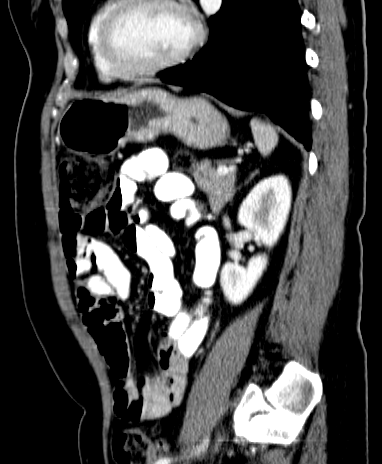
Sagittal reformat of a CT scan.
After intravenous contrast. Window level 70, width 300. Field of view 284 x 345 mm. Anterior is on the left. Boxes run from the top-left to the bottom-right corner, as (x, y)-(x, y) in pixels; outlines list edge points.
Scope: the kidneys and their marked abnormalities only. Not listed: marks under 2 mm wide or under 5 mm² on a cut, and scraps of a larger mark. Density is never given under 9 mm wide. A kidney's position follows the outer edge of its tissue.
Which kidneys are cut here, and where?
Left kidney tissue: in two parts, outline (258, 254) (263, 254) (267, 260) (265, 269) (260, 279) (244, 301) (240, 304) (231, 304) (224, 297) (221, 290) (220, 269) (226, 262) (232, 262) (235, 264) (241, 264) (243, 266) (245, 266) (253, 256) and outline (280, 174) (284, 175) (287, 178) (291, 187) (291, 208) (287, 222) (279, 239) (272, 248) (267, 248) (261, 244) (260, 239) (255, 234) (253, 235) (249, 230) (245, 230) (238, 223) (238, 213) (242, 202) (257, 183) (269, 176).
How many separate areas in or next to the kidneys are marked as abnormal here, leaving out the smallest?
None.
No abnormality is recorded in the left kidney on this cut.